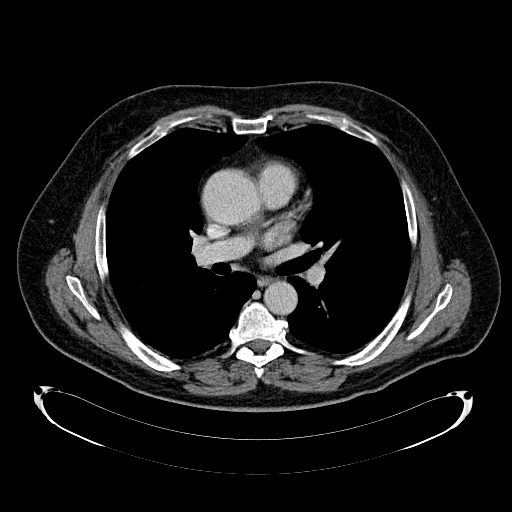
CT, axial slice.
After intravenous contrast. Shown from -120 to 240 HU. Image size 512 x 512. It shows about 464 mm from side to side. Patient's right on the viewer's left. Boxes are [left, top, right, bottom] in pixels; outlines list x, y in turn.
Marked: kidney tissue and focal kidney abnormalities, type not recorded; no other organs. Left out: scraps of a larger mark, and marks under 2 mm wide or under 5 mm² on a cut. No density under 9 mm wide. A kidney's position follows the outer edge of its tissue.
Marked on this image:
This slice is about 15 cm above the level of the kidneys and shows no kidney.